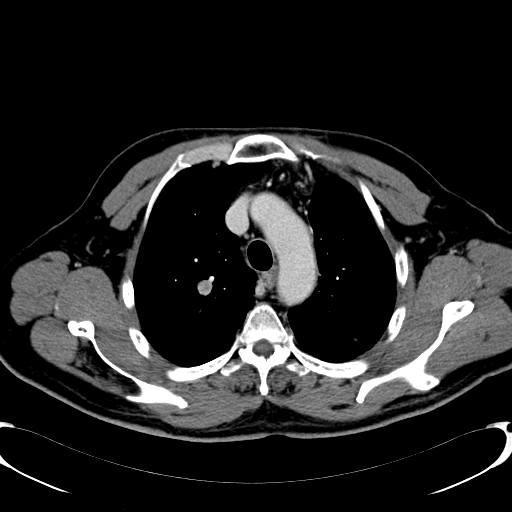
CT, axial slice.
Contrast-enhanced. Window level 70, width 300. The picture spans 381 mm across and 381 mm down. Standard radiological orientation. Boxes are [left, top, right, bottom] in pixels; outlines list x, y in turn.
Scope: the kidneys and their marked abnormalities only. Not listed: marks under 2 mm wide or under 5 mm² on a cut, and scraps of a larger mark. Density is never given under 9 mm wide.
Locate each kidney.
No kidney is on this slice, which lies roughly 22 cm above the level of the kidneys.
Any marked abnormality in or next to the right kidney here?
No.
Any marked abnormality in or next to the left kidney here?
No.